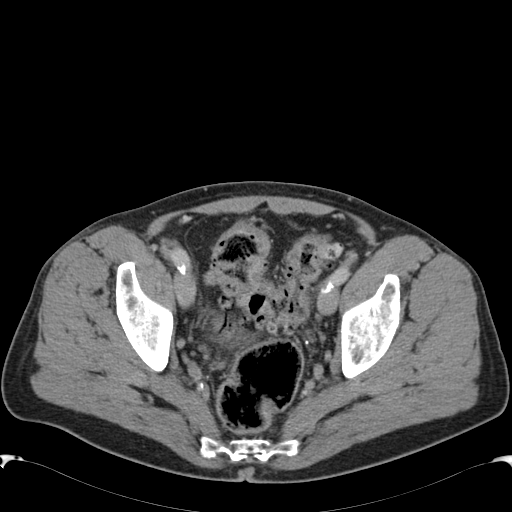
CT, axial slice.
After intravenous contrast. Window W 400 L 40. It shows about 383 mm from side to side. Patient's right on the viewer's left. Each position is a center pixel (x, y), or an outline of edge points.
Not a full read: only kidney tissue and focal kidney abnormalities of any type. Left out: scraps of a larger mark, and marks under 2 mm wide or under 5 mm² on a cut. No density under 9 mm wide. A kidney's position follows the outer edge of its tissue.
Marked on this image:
This slice is about 14 cm below the level of the kidneys and shows no kidney.